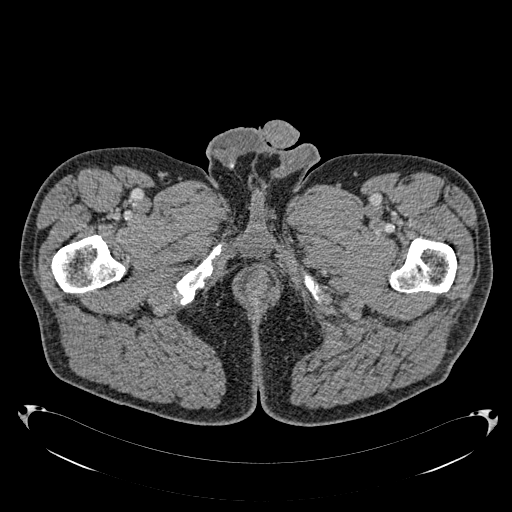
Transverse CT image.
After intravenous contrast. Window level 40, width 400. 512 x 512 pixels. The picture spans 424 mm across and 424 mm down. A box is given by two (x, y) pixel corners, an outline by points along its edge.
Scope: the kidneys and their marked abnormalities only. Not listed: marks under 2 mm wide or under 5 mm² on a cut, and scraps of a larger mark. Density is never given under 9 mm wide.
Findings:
No kidney is on this slice, which lies about 25 cm below the level of the kidney.